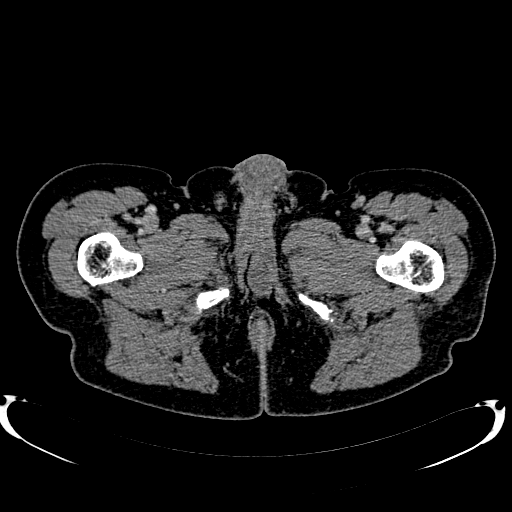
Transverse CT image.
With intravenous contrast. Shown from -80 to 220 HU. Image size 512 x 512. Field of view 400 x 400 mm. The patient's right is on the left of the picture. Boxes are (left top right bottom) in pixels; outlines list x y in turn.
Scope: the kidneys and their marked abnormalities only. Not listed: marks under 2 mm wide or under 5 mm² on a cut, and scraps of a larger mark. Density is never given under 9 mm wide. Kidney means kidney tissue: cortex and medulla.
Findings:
This slice is roughly 24 cm below the level of the kidneys and shows no kidney.